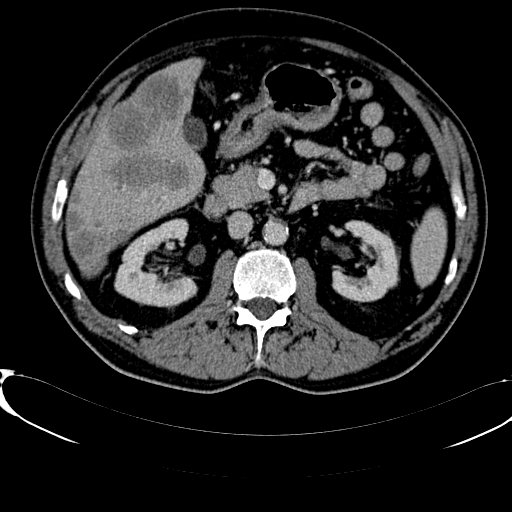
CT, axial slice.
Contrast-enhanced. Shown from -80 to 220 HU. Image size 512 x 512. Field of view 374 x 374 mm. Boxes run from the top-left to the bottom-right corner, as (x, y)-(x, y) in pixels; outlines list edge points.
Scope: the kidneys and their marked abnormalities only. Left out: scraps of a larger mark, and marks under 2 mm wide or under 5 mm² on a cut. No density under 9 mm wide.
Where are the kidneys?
Right kidney tissue: (112, 217)-(198, 310), at the level of its mid portion. Left kidney tissue: (331, 218)-(400, 305); the slice crosses its mid portion.
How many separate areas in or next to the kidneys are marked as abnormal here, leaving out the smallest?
None to list on this cut.
No focal lesion is recorded in the right kidney on this cut.